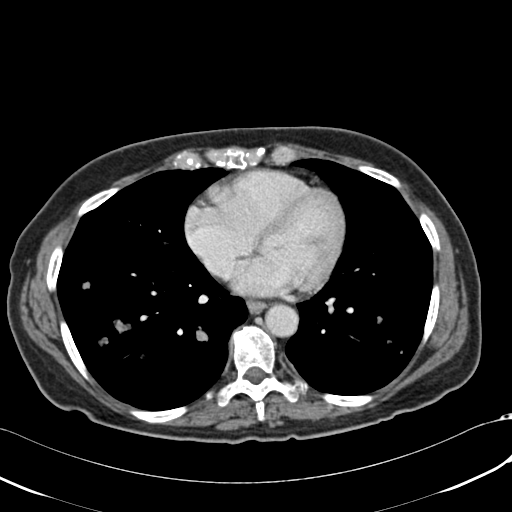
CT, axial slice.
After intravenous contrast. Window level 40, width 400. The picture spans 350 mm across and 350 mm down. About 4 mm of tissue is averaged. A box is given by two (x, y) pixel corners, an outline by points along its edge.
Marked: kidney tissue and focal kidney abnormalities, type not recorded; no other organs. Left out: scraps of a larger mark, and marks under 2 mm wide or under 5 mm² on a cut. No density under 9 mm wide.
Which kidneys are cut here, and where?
The slice lies above the level of the kidneys, by roughly 10 cm; no kidney tissue is cut.
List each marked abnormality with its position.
None.